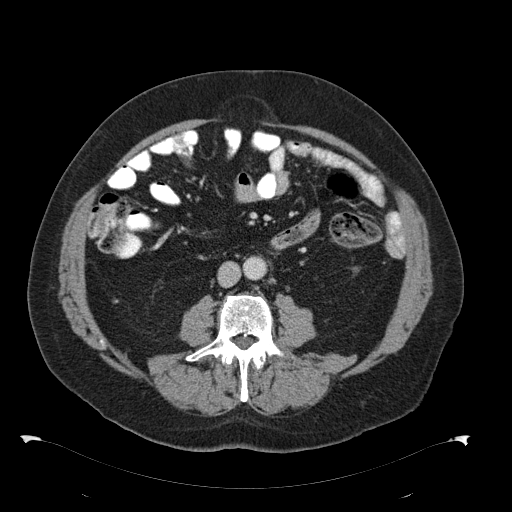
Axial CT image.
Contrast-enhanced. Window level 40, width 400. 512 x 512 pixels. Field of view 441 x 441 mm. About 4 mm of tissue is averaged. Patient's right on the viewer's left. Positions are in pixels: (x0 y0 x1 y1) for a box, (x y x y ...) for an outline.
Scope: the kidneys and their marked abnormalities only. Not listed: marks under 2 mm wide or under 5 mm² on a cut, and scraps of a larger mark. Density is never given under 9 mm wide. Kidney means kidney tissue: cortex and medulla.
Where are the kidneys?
The slice lies below the level of the kidneys, by less than 3 cm; no kidney tissue is cut.
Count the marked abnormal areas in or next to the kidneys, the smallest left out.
None.